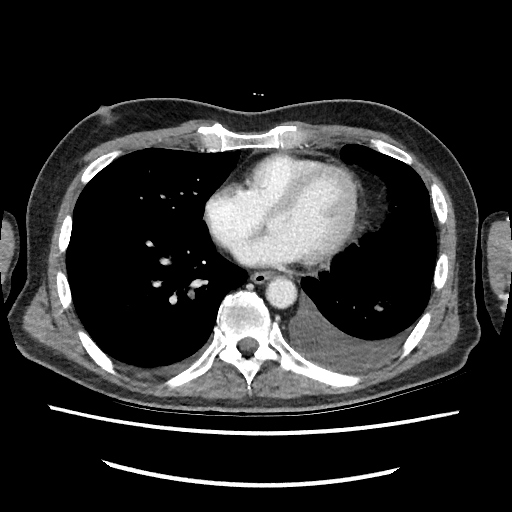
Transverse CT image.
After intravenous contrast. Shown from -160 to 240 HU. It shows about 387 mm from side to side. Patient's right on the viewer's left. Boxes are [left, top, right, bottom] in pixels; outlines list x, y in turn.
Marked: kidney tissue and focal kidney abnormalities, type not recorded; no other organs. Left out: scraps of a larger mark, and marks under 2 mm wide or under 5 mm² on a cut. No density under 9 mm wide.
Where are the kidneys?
The slice lies above the level of the kidney, by about 10 cm; no kidney tissue is cut.
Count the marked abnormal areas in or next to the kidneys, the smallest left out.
None.